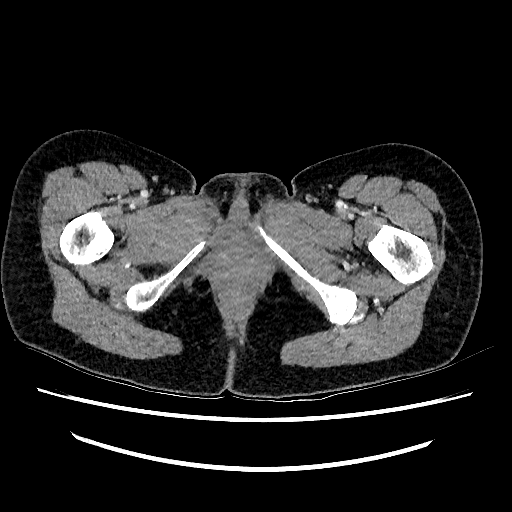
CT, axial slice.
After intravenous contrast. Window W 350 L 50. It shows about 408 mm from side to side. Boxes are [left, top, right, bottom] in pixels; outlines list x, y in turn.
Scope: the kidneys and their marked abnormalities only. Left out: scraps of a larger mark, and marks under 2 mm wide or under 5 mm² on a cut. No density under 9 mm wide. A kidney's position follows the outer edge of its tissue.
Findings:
This slice is roughly 24 cm below the level of the kidneys and shows no kidney.